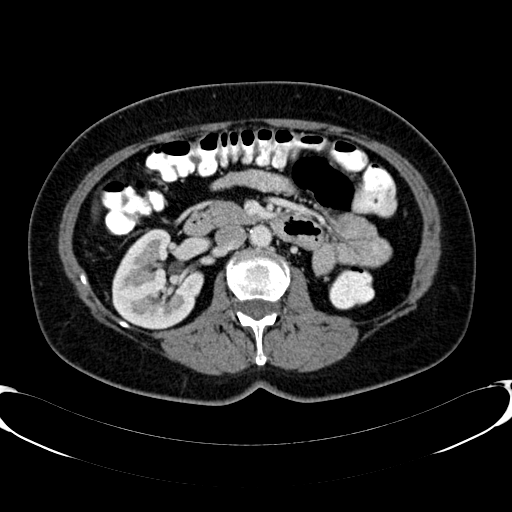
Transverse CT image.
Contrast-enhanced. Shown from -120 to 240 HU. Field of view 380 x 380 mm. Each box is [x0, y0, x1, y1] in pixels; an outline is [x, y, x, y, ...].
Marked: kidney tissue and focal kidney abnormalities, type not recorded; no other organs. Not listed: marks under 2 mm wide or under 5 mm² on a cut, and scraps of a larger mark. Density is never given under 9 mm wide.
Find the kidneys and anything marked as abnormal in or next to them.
The right renal parenchyma is at [110, 228, 205, 331]; the slice crosses its middle third. There is no left kidney.
The right kidney shows no marked lesion here.